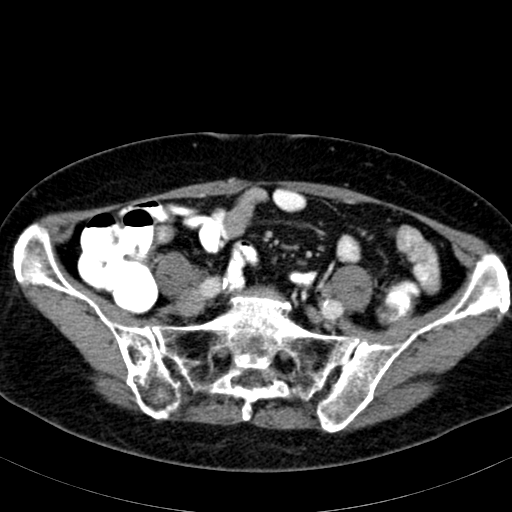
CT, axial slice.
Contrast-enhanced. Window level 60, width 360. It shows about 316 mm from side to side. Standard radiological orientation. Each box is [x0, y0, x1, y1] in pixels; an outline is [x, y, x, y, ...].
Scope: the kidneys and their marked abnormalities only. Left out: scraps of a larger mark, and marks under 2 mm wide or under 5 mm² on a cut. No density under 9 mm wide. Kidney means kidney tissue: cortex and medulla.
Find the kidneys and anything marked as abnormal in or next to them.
No kidney is on this slice, which lies roughly 8 cm below the level of the kidneys.